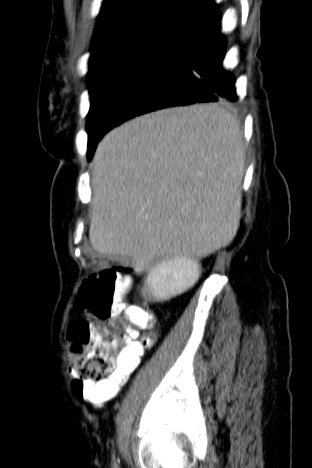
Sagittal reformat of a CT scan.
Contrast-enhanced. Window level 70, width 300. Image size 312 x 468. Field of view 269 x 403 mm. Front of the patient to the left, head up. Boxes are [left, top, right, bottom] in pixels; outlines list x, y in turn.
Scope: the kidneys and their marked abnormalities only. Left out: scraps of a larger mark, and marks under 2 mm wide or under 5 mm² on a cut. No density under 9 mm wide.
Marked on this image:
Right kidney [141, 254, 203, 303].
No focal abnormality is marked in the right kidney on this image.